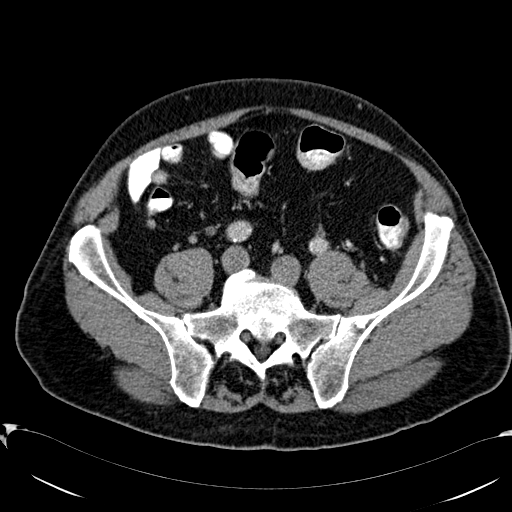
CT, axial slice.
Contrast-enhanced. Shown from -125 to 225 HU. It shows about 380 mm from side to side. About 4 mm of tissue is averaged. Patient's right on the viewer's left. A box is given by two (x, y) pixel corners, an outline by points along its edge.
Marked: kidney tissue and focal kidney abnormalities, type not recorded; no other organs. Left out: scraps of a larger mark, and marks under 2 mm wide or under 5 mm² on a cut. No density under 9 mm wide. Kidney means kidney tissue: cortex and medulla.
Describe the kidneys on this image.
No kidney is on this slice, which lies about 8 cm below the level of the kidney.